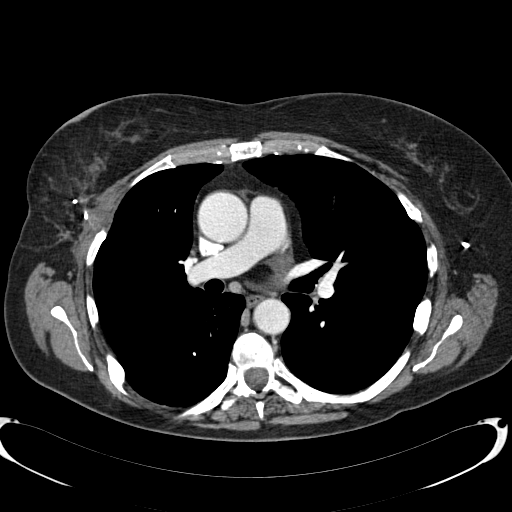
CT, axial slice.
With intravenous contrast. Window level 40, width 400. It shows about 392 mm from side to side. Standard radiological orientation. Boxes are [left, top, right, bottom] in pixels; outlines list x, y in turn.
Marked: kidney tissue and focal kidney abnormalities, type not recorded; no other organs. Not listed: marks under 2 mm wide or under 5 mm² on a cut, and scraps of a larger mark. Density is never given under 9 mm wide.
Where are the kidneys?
No kidney is on this slice, which lies roughly 17 cm above the level of the kidneys.
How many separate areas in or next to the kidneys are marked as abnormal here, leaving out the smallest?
None.